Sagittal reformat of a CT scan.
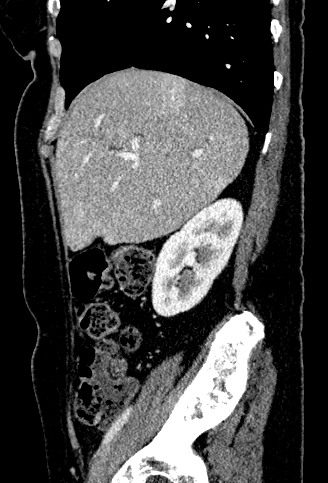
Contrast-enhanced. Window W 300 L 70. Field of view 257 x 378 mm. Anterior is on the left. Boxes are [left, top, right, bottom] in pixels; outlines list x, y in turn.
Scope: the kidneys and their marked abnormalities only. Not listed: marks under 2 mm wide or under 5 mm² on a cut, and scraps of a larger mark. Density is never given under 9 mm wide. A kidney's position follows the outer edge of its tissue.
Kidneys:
Right kidney tissue: [151, 197, 245, 317].
No focal abnormality is marked in the right kidney on this image.